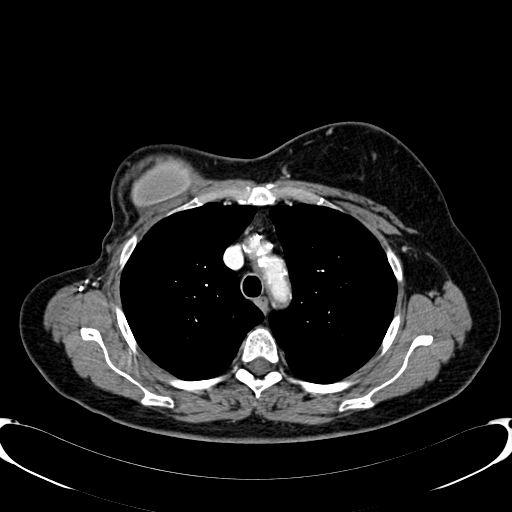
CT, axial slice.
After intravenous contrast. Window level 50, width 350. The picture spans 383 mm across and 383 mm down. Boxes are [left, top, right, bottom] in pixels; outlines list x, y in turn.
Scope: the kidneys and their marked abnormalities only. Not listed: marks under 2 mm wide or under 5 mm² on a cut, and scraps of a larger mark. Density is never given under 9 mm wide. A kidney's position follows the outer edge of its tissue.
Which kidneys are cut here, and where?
No kidney is on this slice, which lies roughly 20 cm above the level of the kidneys.
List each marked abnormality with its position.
None.